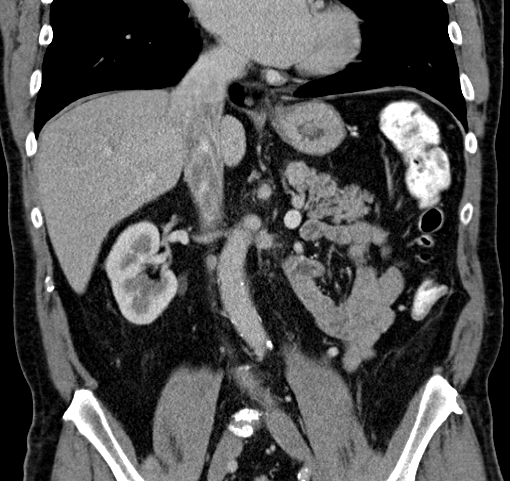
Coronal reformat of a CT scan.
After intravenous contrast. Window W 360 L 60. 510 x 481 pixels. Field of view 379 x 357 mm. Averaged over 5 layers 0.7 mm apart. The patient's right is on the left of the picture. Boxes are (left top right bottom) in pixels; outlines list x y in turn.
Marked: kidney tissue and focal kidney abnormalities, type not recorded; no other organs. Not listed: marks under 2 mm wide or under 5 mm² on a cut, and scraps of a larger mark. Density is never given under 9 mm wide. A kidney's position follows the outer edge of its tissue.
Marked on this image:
Right kidney tissue: outline (140 222 149 222 156 226 158 234 160 236 160 244 154 260 145 266 144 274 147 280 153 284 157 283 161 277 161 266 167 265 169 269 175 274 178 281 176 295 161 315 151 324 132 324 122 314 118 303 115 299 113 287 105 267 107 257 117 241 118 237 130 226). No left kidney on this image.
No abnormality is recorded in the right kidney on this cut.